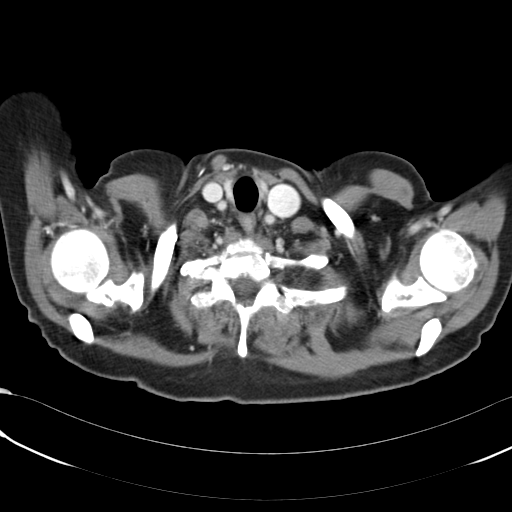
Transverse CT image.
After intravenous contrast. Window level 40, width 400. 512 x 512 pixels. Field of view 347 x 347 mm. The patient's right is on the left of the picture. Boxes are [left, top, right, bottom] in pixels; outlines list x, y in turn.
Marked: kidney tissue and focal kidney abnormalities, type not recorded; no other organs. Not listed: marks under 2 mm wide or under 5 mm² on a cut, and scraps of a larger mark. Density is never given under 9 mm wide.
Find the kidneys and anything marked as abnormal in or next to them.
No kidney is on this slice, which lies about 22 cm above the level of the kidneys.